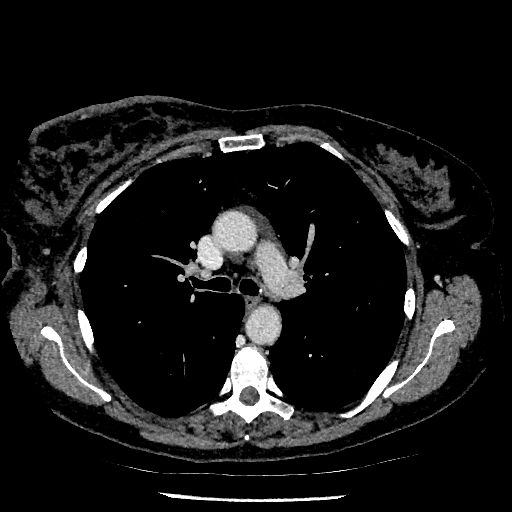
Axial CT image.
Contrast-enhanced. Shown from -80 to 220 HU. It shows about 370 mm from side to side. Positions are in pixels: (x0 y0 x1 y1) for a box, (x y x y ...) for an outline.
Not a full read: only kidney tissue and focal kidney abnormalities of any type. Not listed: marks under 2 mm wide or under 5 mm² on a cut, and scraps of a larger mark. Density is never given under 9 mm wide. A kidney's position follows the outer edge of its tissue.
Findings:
This slice is about 17 cm above the level of the kidneys and shows no kidney.